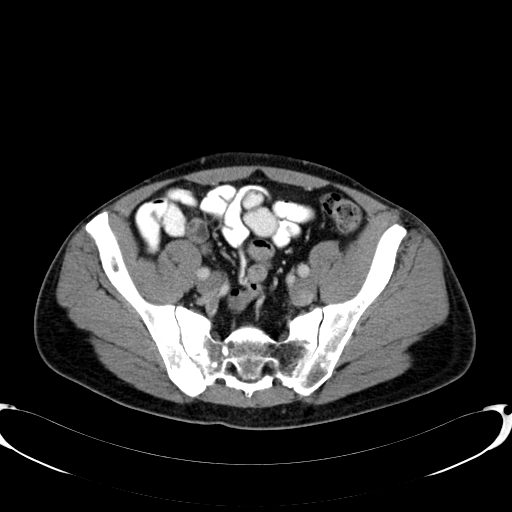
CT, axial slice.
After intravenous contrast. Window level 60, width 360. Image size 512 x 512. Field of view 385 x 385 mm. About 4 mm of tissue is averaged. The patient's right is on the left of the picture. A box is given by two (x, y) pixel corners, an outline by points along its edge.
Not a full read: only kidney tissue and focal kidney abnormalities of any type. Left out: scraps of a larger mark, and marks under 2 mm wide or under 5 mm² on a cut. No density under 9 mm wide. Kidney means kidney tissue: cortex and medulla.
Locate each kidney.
This slice is about 8 cm below the level of the kidneys and shows no kidney.
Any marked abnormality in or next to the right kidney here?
No.
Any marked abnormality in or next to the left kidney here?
No.